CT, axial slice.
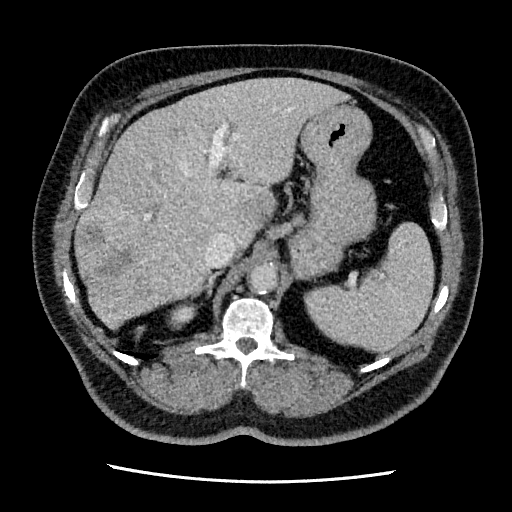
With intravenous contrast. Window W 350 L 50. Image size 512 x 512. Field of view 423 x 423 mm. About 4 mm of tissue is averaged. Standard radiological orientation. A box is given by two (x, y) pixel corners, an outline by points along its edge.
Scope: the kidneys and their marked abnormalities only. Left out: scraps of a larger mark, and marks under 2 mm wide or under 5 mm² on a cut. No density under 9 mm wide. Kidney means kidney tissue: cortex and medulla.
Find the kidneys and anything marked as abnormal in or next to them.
Right kidney (168, 304)-(197, 326), cut through its upper pole. No left kidney on this image.
No focal abnormality is recorded in the right kidney on this cut.